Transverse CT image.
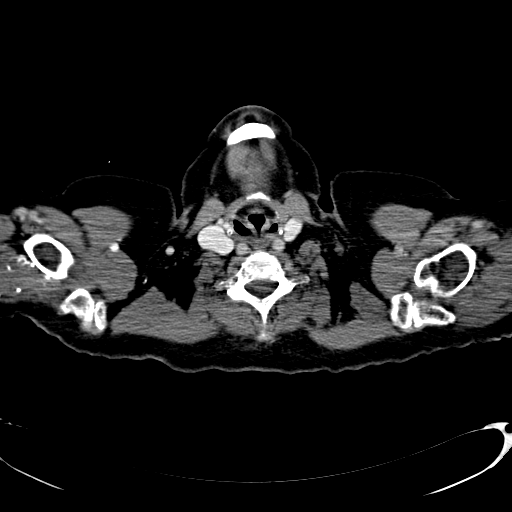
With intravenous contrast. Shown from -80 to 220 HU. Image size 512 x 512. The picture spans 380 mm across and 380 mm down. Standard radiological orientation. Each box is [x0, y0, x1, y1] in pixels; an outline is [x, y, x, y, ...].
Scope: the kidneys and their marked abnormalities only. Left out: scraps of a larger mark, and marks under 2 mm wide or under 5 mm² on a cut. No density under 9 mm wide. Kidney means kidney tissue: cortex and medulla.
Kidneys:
The slice lies above the level of the kidneys, by about 29 cm; no kidney tissue is cut.